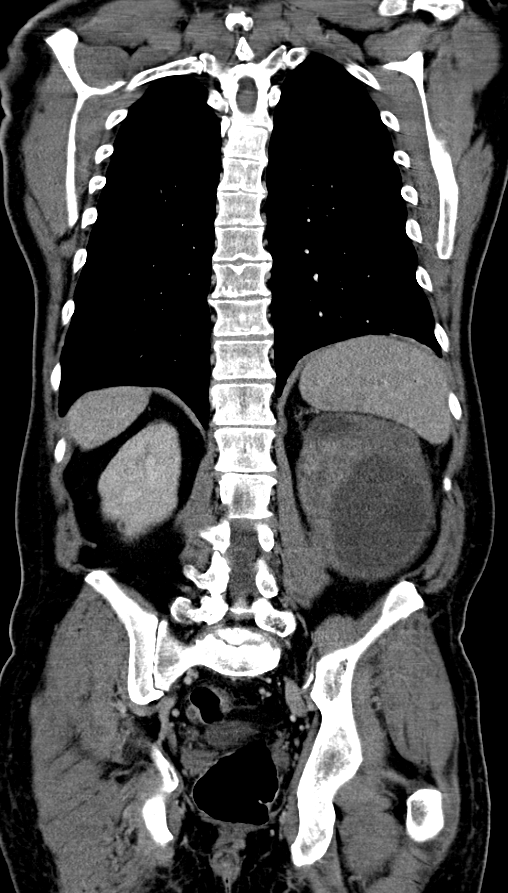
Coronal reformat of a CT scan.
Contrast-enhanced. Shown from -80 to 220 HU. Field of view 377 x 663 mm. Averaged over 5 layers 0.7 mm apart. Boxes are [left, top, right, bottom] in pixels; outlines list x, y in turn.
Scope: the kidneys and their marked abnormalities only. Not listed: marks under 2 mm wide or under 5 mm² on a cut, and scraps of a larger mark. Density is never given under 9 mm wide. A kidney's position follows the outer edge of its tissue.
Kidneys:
Right kidney tissue: [98, 421, 184, 533]. Left kidney tissue: outline [345, 415, 369, 416, 383, 419, 398, 425, 411, 433, 423, 447, 431, 476, 431, 486, 428, 492, 422, 487, 418, 475, 395, 459, 381, 453, 363, 452, 359, 457, 354, 472, 336, 490, 334, 500, 327, 509, 328, 520, 333, 533, 326, 542, 334, 552, 333, 560, 337, 565, 336, 569, 331, 569, 322, 562, 313, 549, 313, 526, 307, 516, 296, 491, 295, 478, 297, 460, 302, 445, 307, 436, 311, 433, 314, 439, 325, 442, 334, 443, 345, 441, 348, 438, 346, 435, 339, 430, 344, 429, 349, 424, 349, 423, 346, 420, 341, 418].
The right kidney has a focal abnormality of 5 by 4 mm, lateral part, at [118, 523, 126, 531]. 30 by 22 mm focal abnormality of the left kidney, outline [325, 418, 342, 418, 349, 421, 350, 422, 349, 425, 345, 429, 342, 429, 340, 430, 347, 435, 348, 440, 344, 442, 332, 443, 331, 442, 323, 442, 313, 439, 311, 430, 317, 422]; attenuation near 10 HU, darker than the nearby kidney tissue (about 40 HU). 94 by 80 mm focal abnormality of the left kidney, outline [362, 452, 375, 452, 385, 454, 398, 460, 418, 474, 420, 482, 428, 494, 429, 514, 432, 522, 432, 532, 423, 550, 411, 564, 392, 574, 379, 578, 351, 577, 337, 572, 337, 566, 333, 561, 334, 553, 326, 543, 327, 538, 333, 532, 328, 522, 326, 510, 333, 500, 338, 486, 353, 472, 357, 464, 359, 455]; attenuation near 10 HU, near water density, darker than the nearby kidney tissue (about 40 HU).
Summary: three separate marked areas; the largest, on the left, measures 94 by 80 mm.